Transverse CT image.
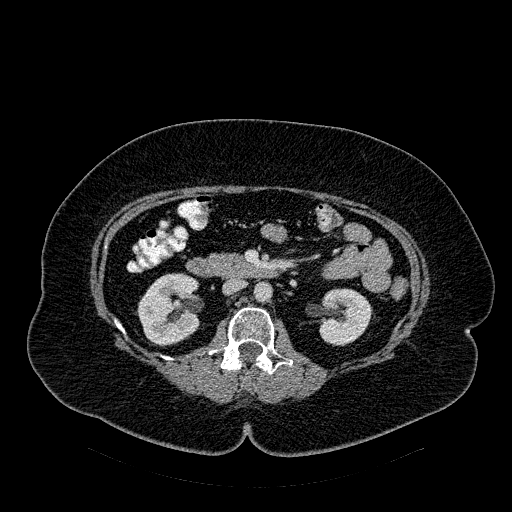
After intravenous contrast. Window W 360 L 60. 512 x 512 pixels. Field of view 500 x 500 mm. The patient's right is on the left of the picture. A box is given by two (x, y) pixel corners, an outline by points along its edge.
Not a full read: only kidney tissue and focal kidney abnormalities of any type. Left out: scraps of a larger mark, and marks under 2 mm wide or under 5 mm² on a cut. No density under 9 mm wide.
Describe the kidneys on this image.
Right kidney tissue: (136, 272)-(201, 347), cut through its middle third. Left kidney tissue: (319, 287)-(373, 346).
No abnormality is recorded in either kidney on this cut.